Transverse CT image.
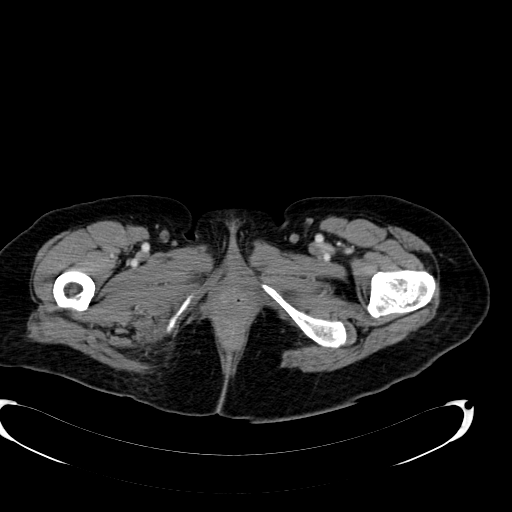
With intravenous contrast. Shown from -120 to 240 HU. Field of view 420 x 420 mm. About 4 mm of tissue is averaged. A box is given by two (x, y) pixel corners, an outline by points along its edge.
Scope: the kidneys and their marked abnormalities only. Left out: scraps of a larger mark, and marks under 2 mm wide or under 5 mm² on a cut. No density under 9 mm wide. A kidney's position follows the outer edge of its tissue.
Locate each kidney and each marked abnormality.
No kidney is on this slice, which lies roughly 24 cm below the level of the kidneys.